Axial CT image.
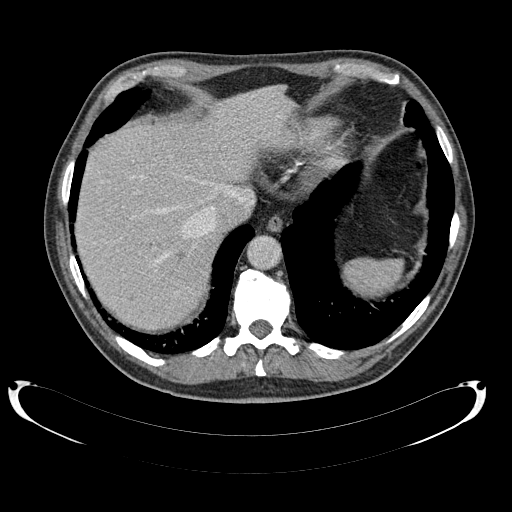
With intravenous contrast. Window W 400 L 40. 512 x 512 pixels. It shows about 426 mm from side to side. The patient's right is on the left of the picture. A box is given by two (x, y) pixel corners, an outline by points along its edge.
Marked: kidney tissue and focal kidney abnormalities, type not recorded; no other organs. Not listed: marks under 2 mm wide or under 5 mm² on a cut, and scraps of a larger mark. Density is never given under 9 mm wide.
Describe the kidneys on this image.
The slice lies above the level of the kidneys, by about 3 cm; no kidney tissue is cut.